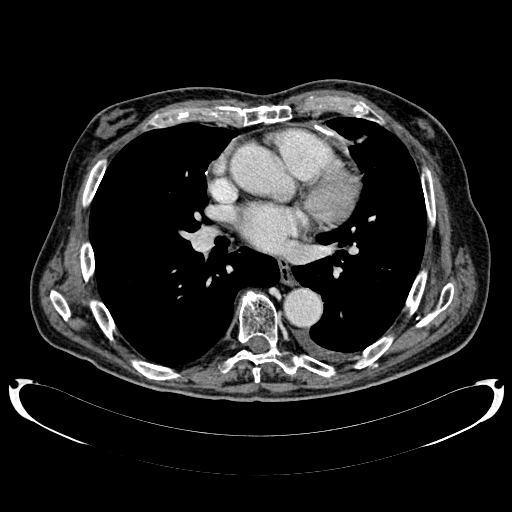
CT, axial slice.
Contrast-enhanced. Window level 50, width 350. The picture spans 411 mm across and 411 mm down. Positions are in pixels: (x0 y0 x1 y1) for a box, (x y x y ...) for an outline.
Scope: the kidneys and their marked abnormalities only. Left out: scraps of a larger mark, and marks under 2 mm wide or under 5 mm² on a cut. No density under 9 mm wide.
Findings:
This slice is roughly 13 cm above the level of the kidneys and shows no kidney.